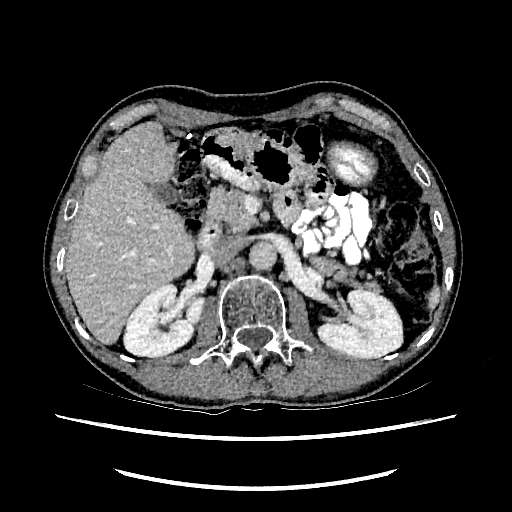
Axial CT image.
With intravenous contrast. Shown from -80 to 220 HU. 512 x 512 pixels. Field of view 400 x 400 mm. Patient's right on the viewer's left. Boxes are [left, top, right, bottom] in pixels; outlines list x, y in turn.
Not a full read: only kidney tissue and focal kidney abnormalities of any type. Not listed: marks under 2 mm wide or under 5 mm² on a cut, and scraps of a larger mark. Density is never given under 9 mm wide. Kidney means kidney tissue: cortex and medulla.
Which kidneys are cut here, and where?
Right kidney [123, 284, 205, 359], at the level of its middle third. Left kidney tissue: [317, 286, 405, 360], at the level of its middle third.
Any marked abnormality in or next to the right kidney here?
No. The right kidney shows no marked lesion here.
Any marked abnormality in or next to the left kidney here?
No. No lesion is recorded in the left kidney on this cut.